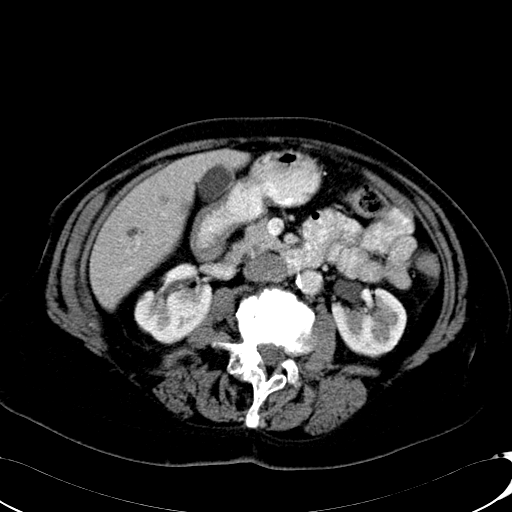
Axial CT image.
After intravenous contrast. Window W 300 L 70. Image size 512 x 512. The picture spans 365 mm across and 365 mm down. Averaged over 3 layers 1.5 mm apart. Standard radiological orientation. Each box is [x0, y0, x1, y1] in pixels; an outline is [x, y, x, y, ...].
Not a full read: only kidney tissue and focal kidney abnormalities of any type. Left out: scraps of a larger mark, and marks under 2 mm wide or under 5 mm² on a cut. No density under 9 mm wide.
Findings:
Right kidney tissue: [133, 284, 214, 346], at the level of its mid portion. The left renal parenchyma is at [330, 287, 409, 360].
- Focal abnormality of the right kidney, at [139, 293, 146, 301]; under 5 mm on this cut.
No focal abnormality is recorded in the left kidney on this cut.